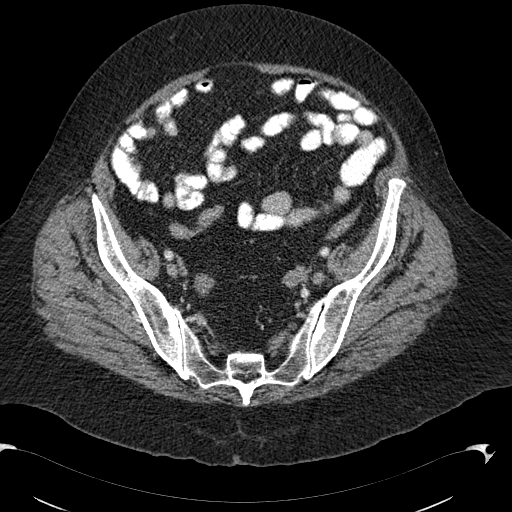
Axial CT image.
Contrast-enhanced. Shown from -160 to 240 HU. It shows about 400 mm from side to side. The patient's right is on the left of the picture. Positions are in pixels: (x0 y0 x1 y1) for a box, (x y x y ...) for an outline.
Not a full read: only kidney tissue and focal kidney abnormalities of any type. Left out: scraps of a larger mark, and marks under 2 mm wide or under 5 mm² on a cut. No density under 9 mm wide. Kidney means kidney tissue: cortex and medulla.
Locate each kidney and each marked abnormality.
No kidney is on this slice, which lies about 10 cm below the level of the kidneys.